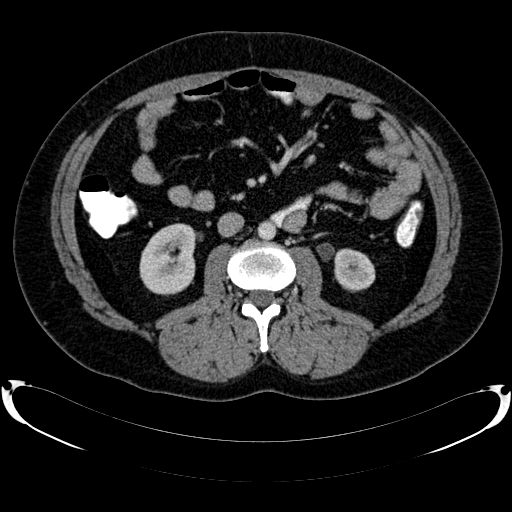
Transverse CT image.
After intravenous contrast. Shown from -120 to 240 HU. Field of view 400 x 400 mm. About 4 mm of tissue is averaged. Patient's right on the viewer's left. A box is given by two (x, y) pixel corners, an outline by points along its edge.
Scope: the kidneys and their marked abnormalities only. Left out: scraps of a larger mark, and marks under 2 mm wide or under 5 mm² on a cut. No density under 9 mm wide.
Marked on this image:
Right kidney (139, 222)-(198, 296). Left kidney tissue: (333, 246)-(377, 293), cut through its lower pole.
No focal abnormality is marked in either kidney on this image.